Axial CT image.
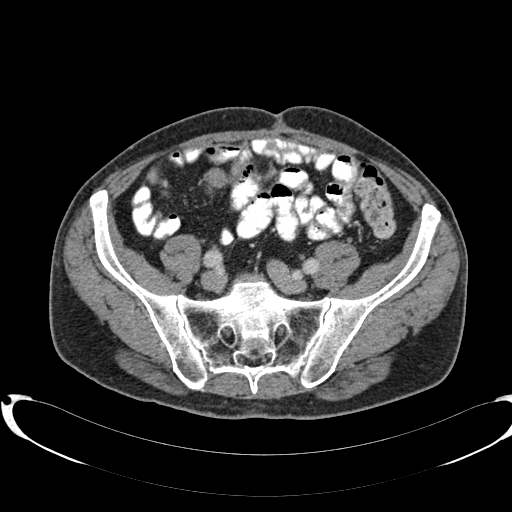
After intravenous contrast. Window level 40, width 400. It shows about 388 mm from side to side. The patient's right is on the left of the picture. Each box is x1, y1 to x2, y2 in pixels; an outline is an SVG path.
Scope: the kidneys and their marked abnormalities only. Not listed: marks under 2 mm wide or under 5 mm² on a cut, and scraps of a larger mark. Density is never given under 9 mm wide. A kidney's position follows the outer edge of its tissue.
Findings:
The slice lies below the level of the kidneys, by about 6 cm; no kidney tissue is cut.